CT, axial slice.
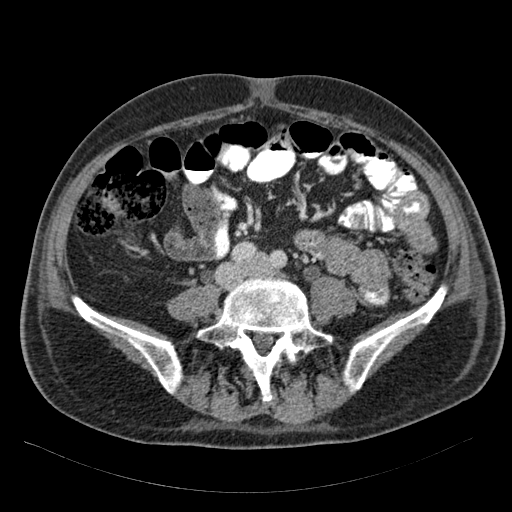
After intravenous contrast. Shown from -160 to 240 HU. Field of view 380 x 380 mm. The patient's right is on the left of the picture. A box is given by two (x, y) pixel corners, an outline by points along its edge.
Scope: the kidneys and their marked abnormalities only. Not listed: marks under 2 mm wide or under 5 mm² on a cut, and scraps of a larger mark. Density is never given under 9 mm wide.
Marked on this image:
This slice is less than 3 cm below the level of the kidneys and shows no kidney.